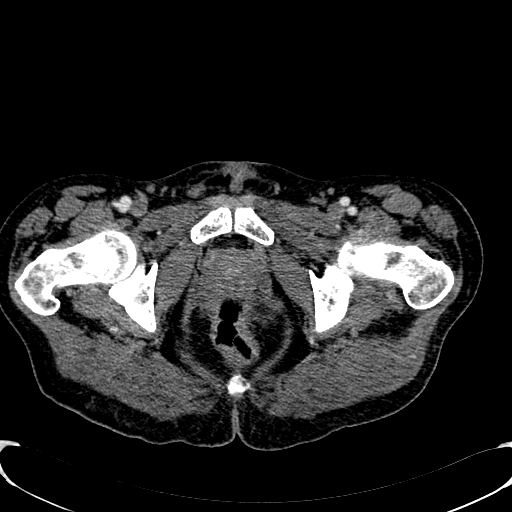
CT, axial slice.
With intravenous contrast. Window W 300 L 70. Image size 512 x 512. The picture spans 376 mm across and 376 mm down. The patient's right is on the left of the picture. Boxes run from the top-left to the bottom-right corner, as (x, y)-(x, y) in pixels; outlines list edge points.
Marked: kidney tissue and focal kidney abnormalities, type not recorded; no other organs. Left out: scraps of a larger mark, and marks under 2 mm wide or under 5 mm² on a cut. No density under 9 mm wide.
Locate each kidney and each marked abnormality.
No kidney is on this slice, which lies about 18 cm below the level of the kidneys.